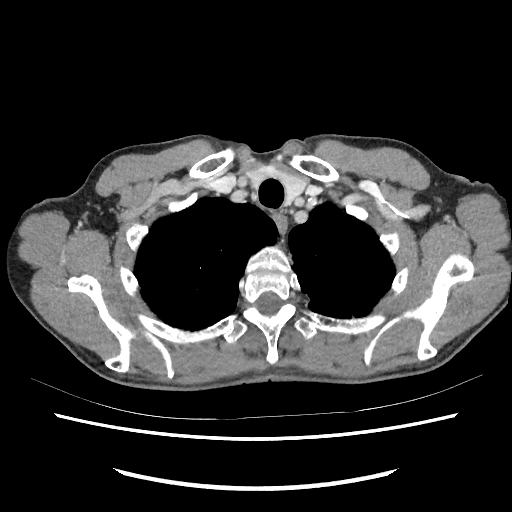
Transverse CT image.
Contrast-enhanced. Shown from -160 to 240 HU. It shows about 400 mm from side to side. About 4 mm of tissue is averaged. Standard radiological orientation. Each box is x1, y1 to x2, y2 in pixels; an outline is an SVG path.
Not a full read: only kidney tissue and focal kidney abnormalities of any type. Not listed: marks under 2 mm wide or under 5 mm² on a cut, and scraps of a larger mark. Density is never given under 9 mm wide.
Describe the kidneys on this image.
The slice lies above the level of the kidneys, by about 24 cm; no kidney tissue is cut.